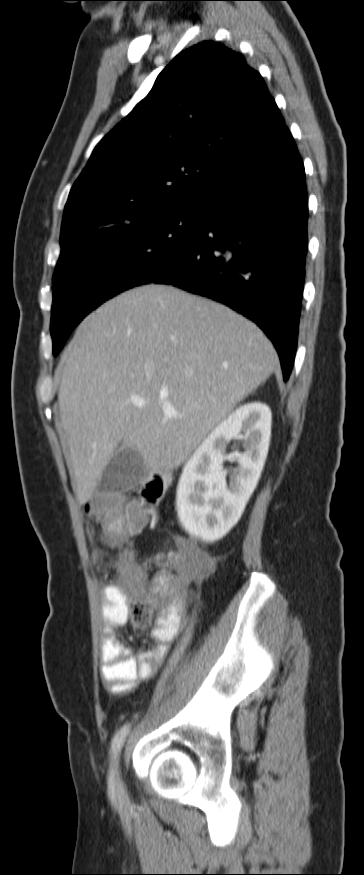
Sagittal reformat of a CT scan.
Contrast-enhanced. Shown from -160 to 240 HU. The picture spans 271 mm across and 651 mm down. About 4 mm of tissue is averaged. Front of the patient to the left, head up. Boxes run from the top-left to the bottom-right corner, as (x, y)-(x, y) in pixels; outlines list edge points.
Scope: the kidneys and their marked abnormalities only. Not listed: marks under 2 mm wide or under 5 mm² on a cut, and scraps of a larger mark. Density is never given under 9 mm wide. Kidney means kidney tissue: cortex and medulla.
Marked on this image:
The right renal parenchyma is at (174, 399)-(274, 544).
No focal abnormality is marked in the right kidney on this image.